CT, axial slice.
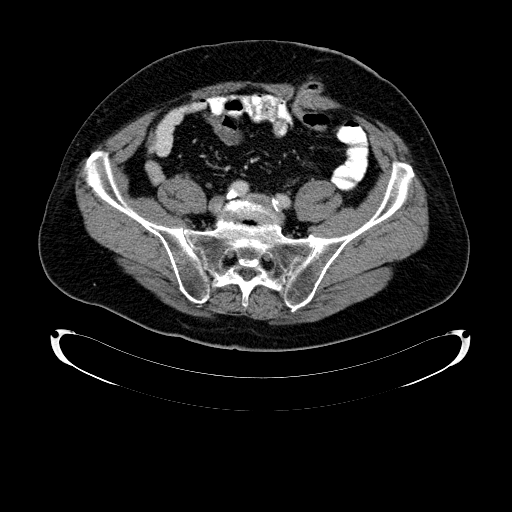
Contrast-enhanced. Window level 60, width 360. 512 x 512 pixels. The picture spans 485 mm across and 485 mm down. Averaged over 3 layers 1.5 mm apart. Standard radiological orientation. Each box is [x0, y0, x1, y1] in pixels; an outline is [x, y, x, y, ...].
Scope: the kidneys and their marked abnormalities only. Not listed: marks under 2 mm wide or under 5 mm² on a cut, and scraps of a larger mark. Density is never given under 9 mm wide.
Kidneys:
No kidney is on this slice, which lies about 6 cm below the level of the kidneys.